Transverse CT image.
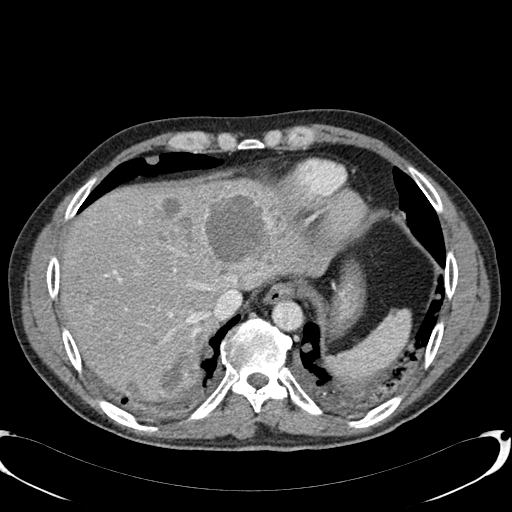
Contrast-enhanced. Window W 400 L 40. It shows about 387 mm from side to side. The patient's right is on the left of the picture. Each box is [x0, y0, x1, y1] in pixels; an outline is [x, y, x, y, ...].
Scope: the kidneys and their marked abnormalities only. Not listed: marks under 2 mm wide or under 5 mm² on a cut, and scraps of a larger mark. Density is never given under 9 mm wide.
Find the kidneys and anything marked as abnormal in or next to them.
This slice is about 4 cm above the level of the kidney and shows no kidney.